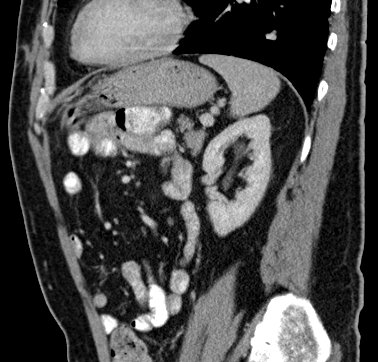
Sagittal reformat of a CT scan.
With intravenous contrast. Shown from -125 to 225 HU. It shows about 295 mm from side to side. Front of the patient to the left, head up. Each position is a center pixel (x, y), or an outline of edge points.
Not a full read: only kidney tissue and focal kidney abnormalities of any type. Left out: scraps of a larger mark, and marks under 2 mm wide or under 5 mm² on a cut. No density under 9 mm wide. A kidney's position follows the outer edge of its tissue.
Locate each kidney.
Left kidney tissue: outline (257, 115) (263, 115) (268, 118) (271, 125) (270, 180) (260, 203) (251, 217) (237, 229) (224, 236) (220, 236) (214, 229) (210, 219) (208, 203) (210, 200) (216, 200) (229, 204) (243, 190) (247, 184) (247, 170) (251, 164) (252, 159) (253, 154) (251, 151) (251, 143) (248, 138) (244, 137) (241, 137) (232, 142) (227, 147) (224, 153) (223, 164) (217, 172) (205, 172) (203, 167) (204, 154) (212, 140) (223, 130) (238, 121).
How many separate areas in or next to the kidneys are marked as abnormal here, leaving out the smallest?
None.
The left kidney shows no marked focal abnormality here.